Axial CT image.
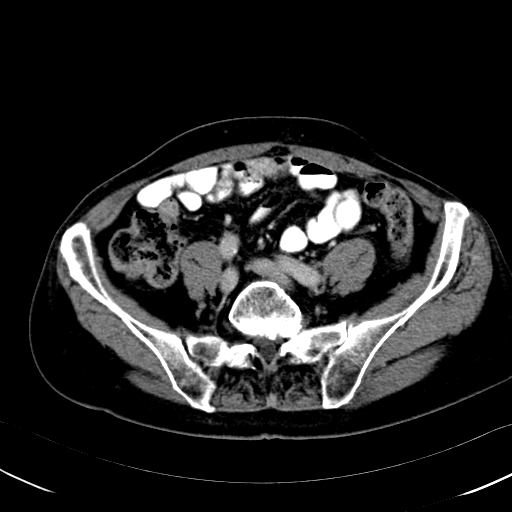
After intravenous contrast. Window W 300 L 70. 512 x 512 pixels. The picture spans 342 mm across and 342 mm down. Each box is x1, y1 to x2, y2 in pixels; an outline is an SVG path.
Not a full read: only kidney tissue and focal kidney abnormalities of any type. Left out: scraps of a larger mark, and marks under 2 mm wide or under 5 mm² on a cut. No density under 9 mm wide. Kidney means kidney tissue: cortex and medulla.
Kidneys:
The slice lies below the level of the kidneys, by about 4 cm; no kidney tissue is cut.